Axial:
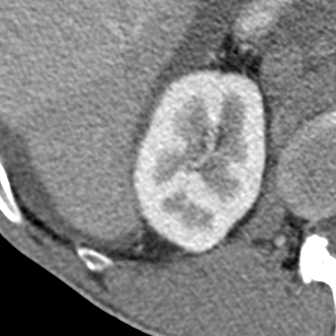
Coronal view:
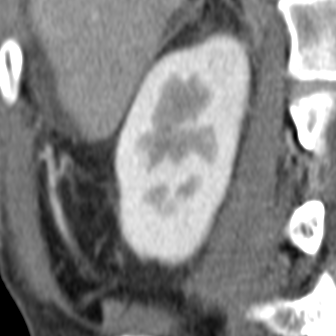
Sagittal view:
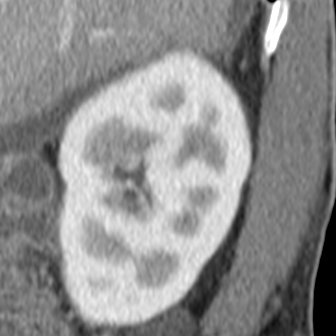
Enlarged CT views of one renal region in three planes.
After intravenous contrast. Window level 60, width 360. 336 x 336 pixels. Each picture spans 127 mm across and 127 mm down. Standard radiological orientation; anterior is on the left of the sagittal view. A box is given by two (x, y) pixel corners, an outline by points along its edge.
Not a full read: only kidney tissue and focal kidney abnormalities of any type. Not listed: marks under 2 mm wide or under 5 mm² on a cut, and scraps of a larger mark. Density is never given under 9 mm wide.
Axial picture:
Right kidney (131, 70)-(269, 254), cut through its upper pole.
No focal abnormality is marked in the right kidney on this image.
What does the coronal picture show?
The right renal parenchyma is at (112, 32)-(252, 268).
No focal abnormality is marked in the right kidney on this image.
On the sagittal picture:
The right renal parenchyma is at (56, 48)-(255, 325).
The right kidney shows no marked abnormality here.